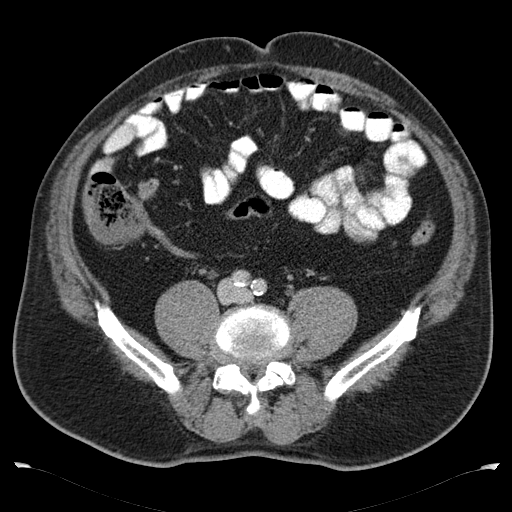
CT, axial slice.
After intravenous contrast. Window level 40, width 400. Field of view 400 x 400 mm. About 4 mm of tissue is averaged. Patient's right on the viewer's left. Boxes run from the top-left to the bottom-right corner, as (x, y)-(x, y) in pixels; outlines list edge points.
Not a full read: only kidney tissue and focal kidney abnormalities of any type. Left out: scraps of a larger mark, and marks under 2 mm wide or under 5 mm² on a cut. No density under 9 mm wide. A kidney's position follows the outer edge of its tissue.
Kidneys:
The slice lies below the level of the kidneys, by roughly 4 cm; no kidney tissue is cut.